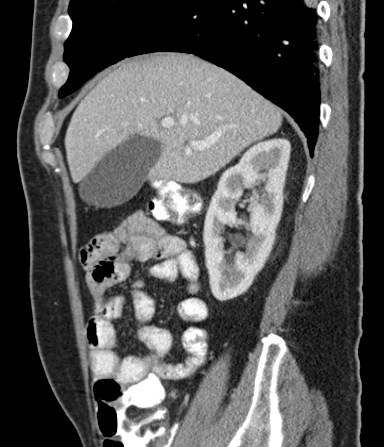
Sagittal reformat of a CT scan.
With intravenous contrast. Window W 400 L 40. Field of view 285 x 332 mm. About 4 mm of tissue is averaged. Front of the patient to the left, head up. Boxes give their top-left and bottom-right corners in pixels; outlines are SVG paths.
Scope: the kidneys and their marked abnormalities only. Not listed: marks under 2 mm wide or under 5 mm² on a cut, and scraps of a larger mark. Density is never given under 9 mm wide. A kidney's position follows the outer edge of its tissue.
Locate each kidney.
Right kidney tissue: outline M272 139H284L290 144V155L286 167L285 182L282 190L283 207L276 230V236L267 259L254 277L249 287L240 295L225 301H219L212 291L210 273L206 263V246L204 240V227L206 216L218 188L219 182L225 172L238 163L241 159V156L244 155L250 148Z.
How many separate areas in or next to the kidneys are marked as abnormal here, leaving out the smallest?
None.
No focal abnormality is marked in the right kidney on this image.